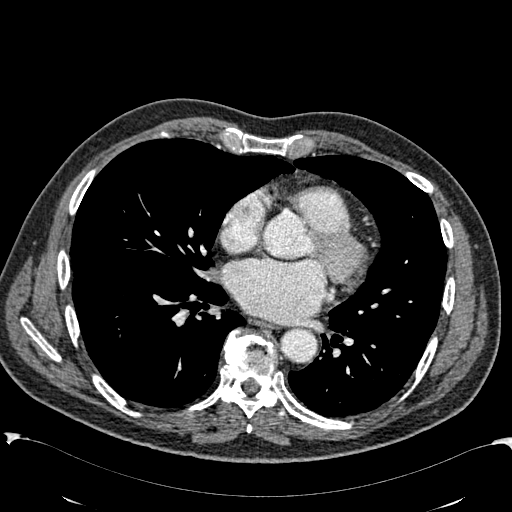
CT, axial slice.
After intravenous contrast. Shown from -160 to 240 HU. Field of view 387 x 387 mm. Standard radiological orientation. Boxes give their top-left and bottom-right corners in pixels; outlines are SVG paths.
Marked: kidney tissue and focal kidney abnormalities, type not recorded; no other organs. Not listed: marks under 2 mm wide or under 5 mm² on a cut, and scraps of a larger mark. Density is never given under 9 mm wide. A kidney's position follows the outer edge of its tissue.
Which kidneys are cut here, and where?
No kidney is on this slice, which lies roughly 10 cm above the level of the kidneys.
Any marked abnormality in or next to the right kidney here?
No.
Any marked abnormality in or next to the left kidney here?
No.